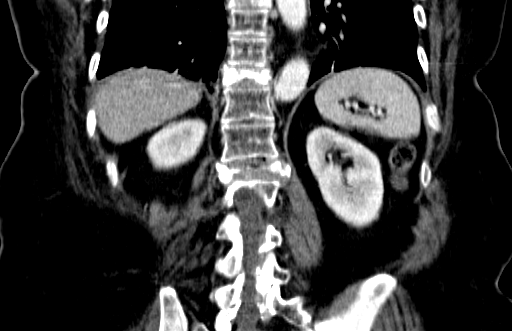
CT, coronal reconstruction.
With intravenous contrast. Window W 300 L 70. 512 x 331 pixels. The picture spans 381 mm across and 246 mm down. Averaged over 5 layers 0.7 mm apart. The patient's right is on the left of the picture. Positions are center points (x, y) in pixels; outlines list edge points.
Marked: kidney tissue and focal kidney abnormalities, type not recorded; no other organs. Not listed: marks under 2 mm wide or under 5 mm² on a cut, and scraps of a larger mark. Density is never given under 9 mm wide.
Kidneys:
Right kidney tissue: outline (181, 119) (202, 119) (205, 121) (206, 127) (203, 142) (200, 145) (195, 156) (183, 164) (179, 166) (174, 166) (172, 168) (160, 168) (155, 165) (150, 156) (149, 143) (157, 133) (159, 133) (165, 128) (166, 125) (169, 125). Left kidney tissue: outline (321, 126) (328, 127) (329, 129) (332, 129) (345, 137) (350, 137) (354, 141) (369, 149) (378, 158) (380, 170) (382, 173) (384, 193) (379, 214) (376, 219) (369, 224) (364, 226) (356, 226) (348, 223) (338, 216) (329, 207) (324, 199) (317, 180) (309, 167) (306, 151) (306, 142) (309, 134) (314, 129).
No focal abnormality is recorded in either kidney on this cut.